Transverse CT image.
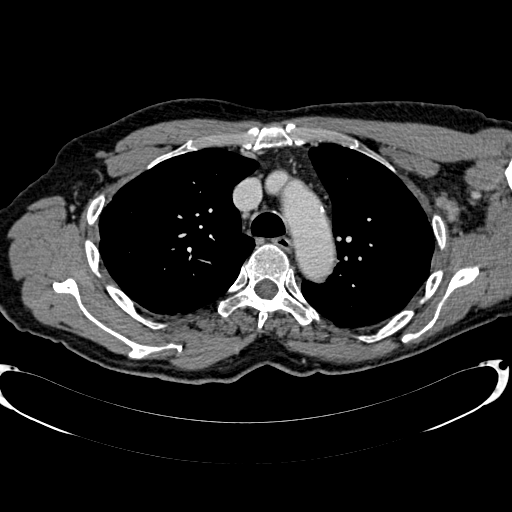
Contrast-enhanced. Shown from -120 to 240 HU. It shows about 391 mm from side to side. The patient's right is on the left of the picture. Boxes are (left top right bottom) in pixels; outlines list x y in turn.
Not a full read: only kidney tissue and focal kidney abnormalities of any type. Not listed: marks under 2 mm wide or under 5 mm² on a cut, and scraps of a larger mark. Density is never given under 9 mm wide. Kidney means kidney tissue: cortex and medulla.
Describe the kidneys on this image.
This slice is roughly 21 cm above the level of the kidneys and shows no kidney.